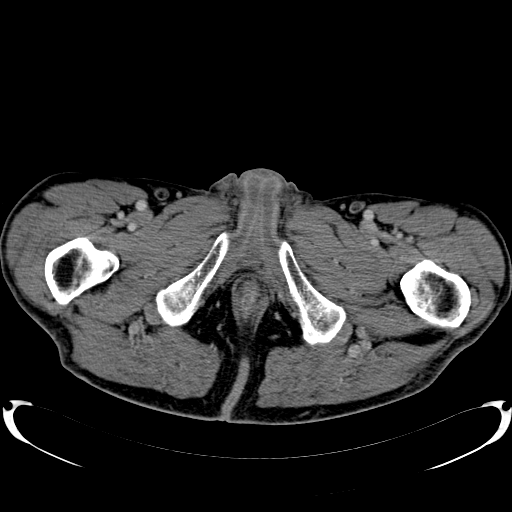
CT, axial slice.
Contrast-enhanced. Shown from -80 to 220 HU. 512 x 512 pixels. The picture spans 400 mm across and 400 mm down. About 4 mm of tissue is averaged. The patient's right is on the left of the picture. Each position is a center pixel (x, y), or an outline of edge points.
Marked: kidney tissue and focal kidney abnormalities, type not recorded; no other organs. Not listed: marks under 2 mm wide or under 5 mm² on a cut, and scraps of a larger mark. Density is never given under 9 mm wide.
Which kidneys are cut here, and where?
This slice is about 21 cm below the level of the kidneys and shows no kidney.
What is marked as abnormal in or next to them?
None.